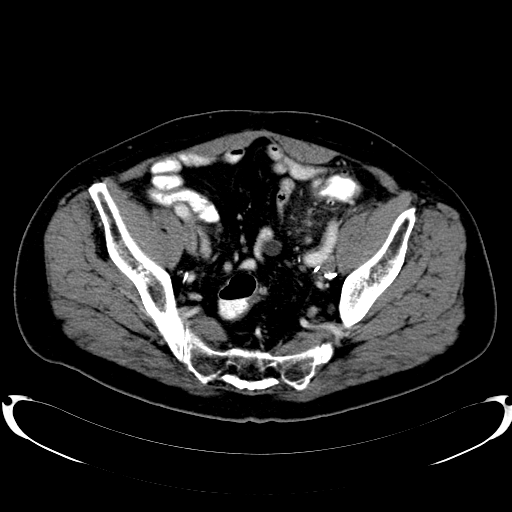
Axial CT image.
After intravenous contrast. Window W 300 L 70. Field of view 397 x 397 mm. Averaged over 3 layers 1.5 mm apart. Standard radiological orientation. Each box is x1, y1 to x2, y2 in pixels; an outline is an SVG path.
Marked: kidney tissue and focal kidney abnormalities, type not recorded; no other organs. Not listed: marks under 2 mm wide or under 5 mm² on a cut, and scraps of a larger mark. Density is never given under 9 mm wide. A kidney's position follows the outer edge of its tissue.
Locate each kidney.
The slice lies below the level of the kidneys, by about 11 cm; no kidney tissue is cut.
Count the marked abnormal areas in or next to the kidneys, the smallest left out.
None.